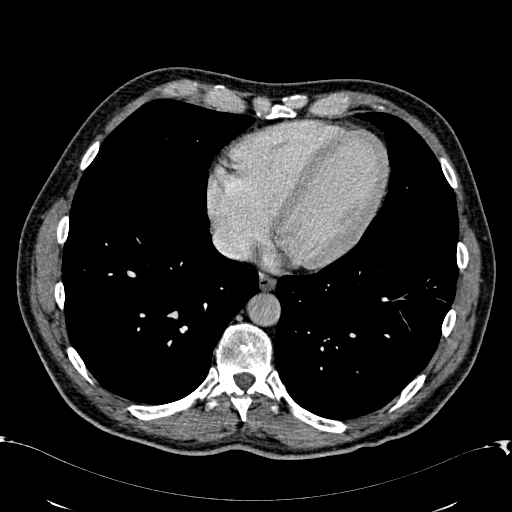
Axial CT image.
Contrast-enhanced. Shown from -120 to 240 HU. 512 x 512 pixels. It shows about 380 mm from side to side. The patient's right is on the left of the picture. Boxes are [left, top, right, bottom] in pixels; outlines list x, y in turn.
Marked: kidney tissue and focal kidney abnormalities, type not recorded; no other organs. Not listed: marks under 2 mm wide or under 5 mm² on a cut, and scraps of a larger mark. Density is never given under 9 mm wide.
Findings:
This slice is roughly 5 cm above the level of the kidneys and shows no kidney.